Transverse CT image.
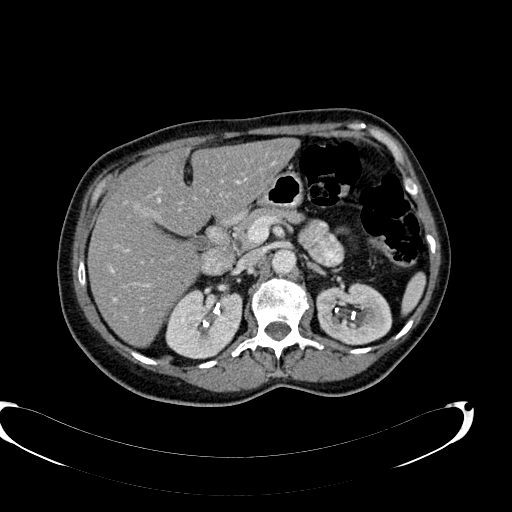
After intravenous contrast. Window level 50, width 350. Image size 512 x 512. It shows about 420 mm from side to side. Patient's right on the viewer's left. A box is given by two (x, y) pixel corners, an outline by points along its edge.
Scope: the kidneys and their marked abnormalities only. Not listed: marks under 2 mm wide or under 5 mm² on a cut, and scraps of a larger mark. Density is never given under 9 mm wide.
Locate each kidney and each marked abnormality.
Right kidney tissue: outline (194, 291) (199, 291) (203, 296) (204, 301) (202, 304) (202, 316) (197, 321) (196, 324) (196, 328) (201, 333) (206, 333) (210, 327) (216, 323) (217, 317) (222, 314) (223, 311) (221, 303) (226, 296) (238, 295) (242, 302) (241, 319) (232, 339) (217, 353) (203, 358) (187, 358) (187, 356) (183, 356) (177, 353) (169, 345) (167, 339) (169, 321) (174, 309) (185, 296); the slice crosses its interpolar region. Left kidney tissue: outline (354, 284) (371, 286) (373, 289) (377, 290) (384, 297) (391, 313) (391, 328) (389, 332) (380, 339) (362, 345) (349, 345) (343, 343) (340, 340) (332, 338) (324, 332) (318, 321) (317, 296) (319, 293) (325, 289) (330, 288) (339, 288) (341, 291) (344, 290) (345, 292) (348, 292) (350, 290) (350, 286).
No focal abnormality is marked in either kidney on this image.